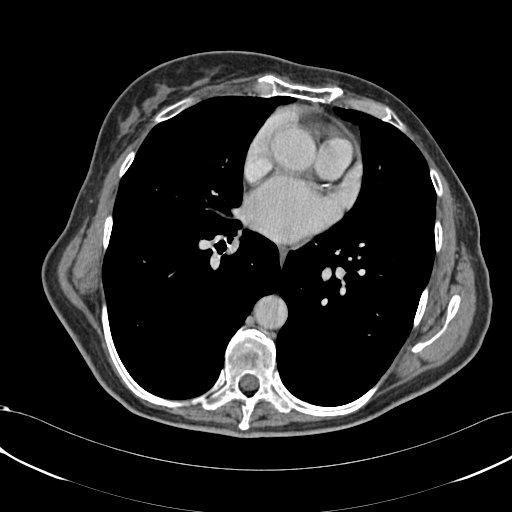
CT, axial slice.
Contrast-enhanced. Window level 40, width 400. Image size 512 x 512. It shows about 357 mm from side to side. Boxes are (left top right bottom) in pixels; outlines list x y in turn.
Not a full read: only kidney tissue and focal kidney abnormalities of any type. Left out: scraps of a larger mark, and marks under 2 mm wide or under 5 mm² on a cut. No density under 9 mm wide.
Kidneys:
No kidney is on this slice, which lies roughly 14 cm above the level of the kidneys.